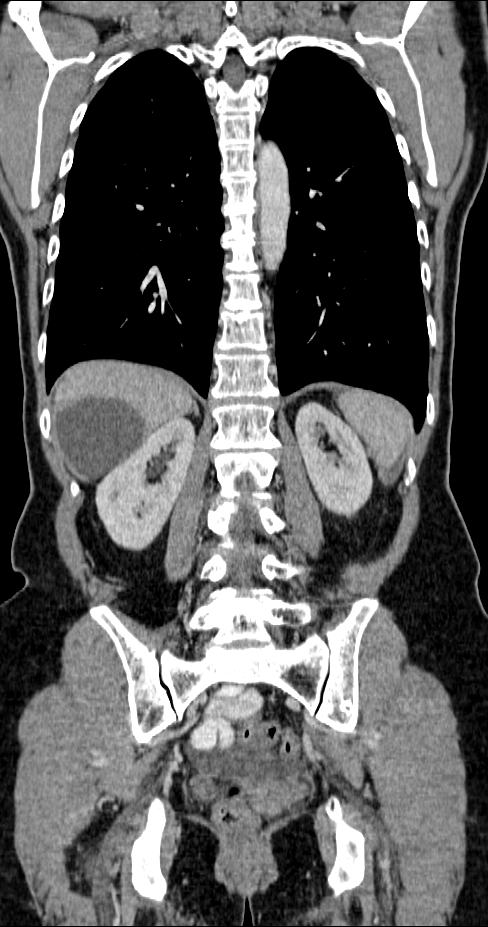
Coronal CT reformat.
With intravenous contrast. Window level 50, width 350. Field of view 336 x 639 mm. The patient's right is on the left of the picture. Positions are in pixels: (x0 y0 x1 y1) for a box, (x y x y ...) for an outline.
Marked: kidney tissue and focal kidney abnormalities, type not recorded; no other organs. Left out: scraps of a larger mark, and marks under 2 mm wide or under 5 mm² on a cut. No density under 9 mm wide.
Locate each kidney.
Right kidney tissue: outline (176 418 186 418 189 420 195 431 194 448 188 464 188 468 185 473 183 485 167 514 165 522 158 530 158 533 154 540 147 546 144 546 142 548 125 548 123 546 120 546 113 540 112 536 108 533 109 530 99 515 99 510 96 503 97 486 117 466 126 461 155 431 157 431 165 424 171 422). Left kidney tissue: outline (311 402 322 405 342 420 359 439 366 453 368 467 371 472 371 491 369 493 369 500 366 501 352 516 346 516 342 513 336 513 334 511 330 511 327 509 325 504 320 500 319 495 315 491 315 486 306 468 304 456 300 450 301 447 299 445 300 442 297 437 296 422 301 407).
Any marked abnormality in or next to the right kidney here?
No. No focal abnormality is marked in the right kidney on this image.
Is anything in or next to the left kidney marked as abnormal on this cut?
No. No focal abnormality is marked in the left kidney on this image.